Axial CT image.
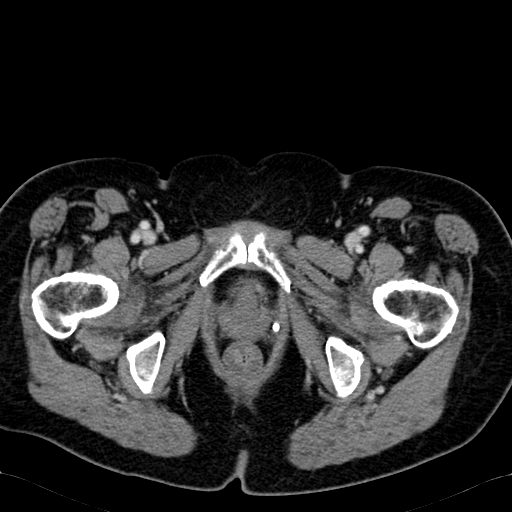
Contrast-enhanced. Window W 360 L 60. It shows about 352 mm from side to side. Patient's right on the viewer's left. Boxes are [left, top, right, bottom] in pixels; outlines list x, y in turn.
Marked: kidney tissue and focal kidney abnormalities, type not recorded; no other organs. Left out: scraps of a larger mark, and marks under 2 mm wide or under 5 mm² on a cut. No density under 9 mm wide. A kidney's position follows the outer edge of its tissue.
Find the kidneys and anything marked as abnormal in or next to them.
The slice lies below the level of the kidney, by roughly 19 cm; no kidney tissue is cut.